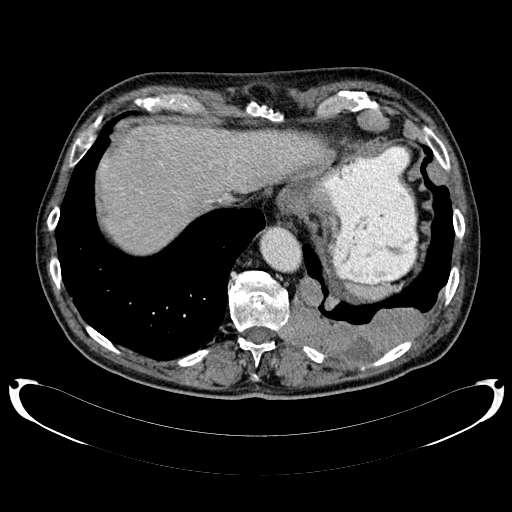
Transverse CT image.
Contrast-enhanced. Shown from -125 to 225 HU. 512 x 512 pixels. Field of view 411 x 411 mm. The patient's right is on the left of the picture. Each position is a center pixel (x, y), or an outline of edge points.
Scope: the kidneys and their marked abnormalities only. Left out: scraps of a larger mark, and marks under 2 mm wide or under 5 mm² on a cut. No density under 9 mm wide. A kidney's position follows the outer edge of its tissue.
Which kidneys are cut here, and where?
The slice lies above the level of the kidneys, by about 4 cm; no kidney tissue is cut.
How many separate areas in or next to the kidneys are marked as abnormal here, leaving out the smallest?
None.